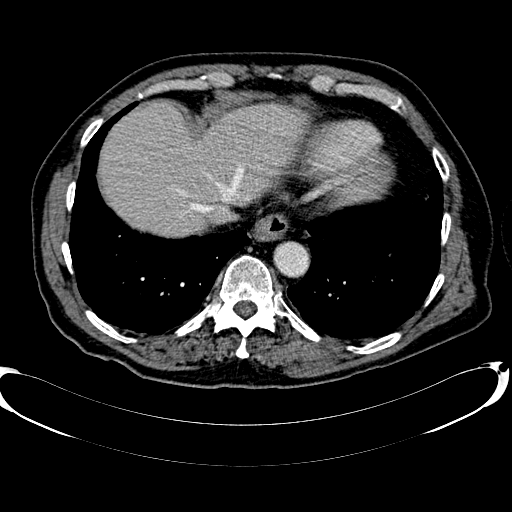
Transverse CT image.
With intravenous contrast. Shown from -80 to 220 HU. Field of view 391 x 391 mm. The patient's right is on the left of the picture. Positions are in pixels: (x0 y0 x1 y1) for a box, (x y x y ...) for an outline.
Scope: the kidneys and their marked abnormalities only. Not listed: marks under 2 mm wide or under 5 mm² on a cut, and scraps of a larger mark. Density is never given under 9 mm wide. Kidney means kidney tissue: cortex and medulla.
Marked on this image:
No kidney is on this slice, which lies roughly 5 cm above the level of the kidneys.